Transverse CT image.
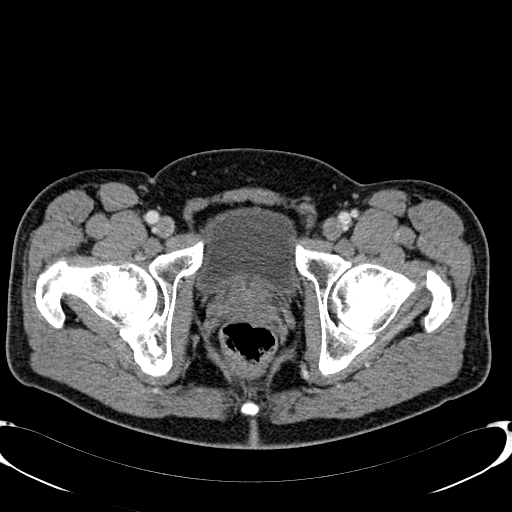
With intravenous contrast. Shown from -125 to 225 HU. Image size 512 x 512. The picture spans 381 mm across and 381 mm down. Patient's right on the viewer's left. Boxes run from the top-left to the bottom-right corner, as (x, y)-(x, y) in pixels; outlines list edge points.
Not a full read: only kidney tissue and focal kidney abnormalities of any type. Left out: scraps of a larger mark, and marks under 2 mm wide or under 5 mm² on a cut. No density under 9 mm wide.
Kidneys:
The slice lies below the level of the kidneys, by about 21 cm; no kidney tissue is cut.